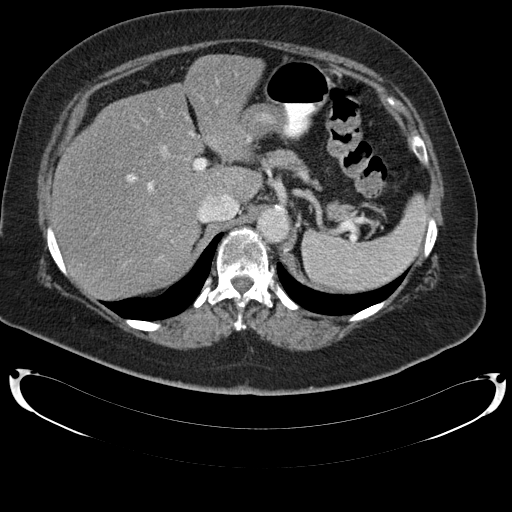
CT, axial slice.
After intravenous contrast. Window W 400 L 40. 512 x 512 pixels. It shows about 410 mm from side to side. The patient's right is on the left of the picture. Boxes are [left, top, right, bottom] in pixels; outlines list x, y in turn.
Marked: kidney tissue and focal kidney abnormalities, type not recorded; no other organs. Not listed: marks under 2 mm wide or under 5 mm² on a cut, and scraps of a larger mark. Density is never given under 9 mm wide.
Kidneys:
No kidney is on this slice, which lies about 4 cm above the level of the kidney.